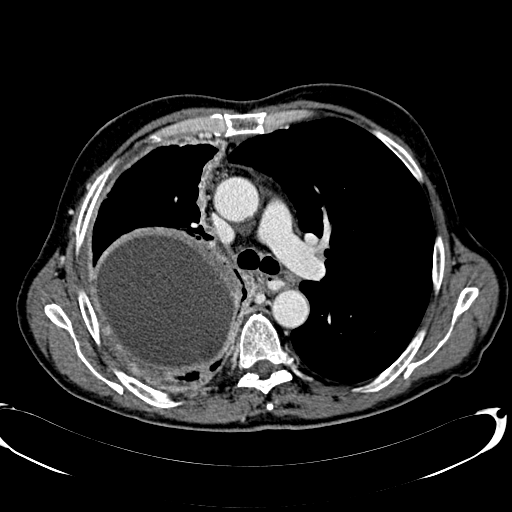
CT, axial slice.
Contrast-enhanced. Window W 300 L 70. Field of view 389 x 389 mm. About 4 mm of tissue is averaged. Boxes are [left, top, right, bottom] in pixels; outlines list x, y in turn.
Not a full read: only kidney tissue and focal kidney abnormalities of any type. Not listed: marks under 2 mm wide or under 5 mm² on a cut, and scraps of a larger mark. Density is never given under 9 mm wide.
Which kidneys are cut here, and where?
The slice lies above the level of the kidney, by roughly 17 cm; no kidney tissue is cut.
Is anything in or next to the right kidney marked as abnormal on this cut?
No.
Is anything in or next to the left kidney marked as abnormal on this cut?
No.